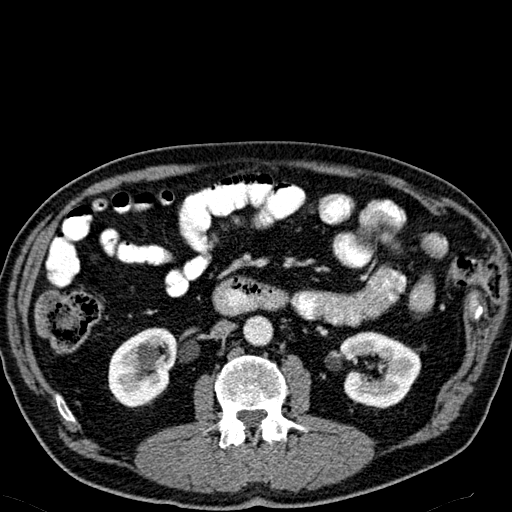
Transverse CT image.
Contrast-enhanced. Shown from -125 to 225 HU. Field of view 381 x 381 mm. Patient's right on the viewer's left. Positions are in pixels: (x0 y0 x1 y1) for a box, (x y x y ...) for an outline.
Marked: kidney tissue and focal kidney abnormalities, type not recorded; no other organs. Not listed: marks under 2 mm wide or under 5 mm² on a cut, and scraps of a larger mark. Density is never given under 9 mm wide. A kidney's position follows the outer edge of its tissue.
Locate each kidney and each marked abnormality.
The right renal parenchyma is at (107 326 179 409). Left kidney tissue: (339 330 423 409).
No lesion is recorded in either kidney on this cut.